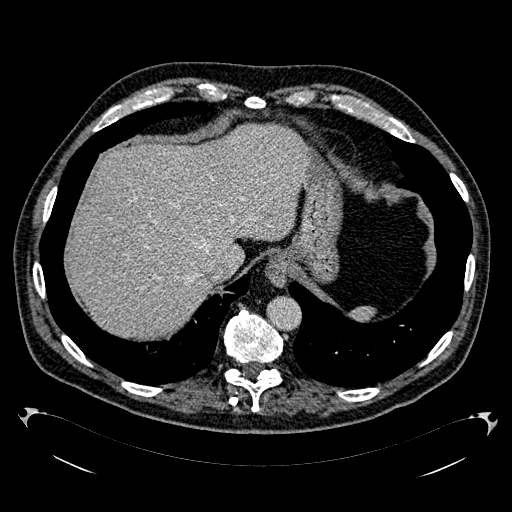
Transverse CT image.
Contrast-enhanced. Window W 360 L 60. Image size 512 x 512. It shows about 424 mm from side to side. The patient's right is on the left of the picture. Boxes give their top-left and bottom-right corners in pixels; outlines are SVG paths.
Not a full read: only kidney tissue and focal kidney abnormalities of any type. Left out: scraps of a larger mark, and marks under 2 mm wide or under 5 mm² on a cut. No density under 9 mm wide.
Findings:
No kidney is on this slice, which lies roughly 5 cm above the level of the kidney.